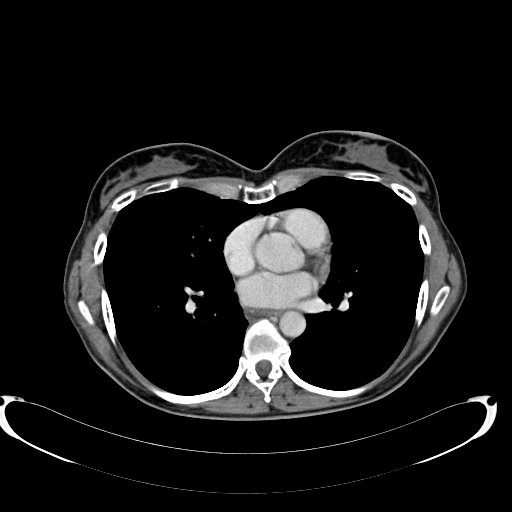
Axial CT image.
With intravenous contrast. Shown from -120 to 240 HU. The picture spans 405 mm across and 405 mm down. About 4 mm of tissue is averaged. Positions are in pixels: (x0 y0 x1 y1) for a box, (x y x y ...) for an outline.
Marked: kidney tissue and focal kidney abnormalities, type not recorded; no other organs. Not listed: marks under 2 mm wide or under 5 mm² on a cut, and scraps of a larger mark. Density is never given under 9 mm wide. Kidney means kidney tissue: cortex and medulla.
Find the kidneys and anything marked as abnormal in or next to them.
This slice is roughly 12 cm above the level of the kidney and shows no kidney.